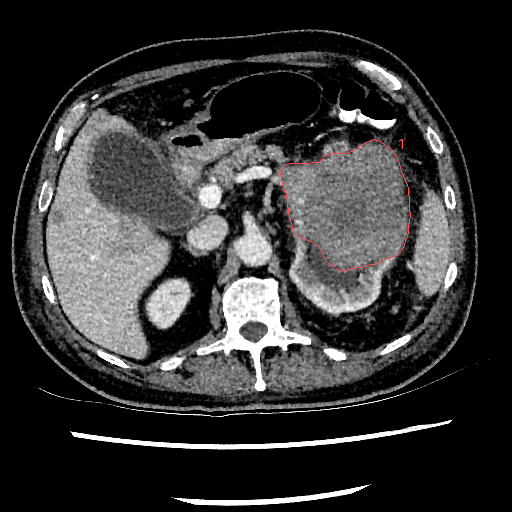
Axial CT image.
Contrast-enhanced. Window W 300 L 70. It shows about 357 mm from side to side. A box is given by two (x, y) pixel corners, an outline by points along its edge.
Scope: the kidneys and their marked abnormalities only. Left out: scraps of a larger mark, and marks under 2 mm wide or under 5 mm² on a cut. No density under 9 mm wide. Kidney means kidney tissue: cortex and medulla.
Right kidney tissue: outline (181, 278) (183, 280) (188, 281) (191, 285) (191, 300) (186, 305) (185, 310) (182, 312) (181, 316) (176, 319) (174, 324) (165, 328) (153, 326) (146, 317) (146, 300) (148, 299) (149, 295) (165, 281) (180, 280), cut through its upper pole. Left kidney tissue: outline (295, 234) (312, 240) (318, 244) (323, 250) (327, 260) (339, 269) (346, 269) (356, 266) (362, 266) (369, 263) (375, 263) (397, 253) (398, 258) (384, 274) (381, 284) (380, 297) (376, 303) (369, 308) (359, 309) (358, 309) (360, 311) (357, 312) (346, 312) (338, 314) (326, 313) (319, 307) (317, 307) (303, 293) (301, 293) (301, 291) (293, 283) (290, 277) (290, 267) (293, 263) (296, 254).
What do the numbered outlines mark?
1. 99 by 89 mm lesion of the left kidney, average density 65 HU, higher than the kidney tissue beside it (about 30 HU).